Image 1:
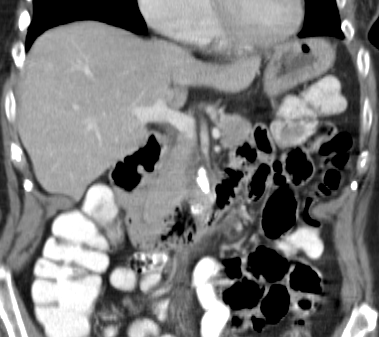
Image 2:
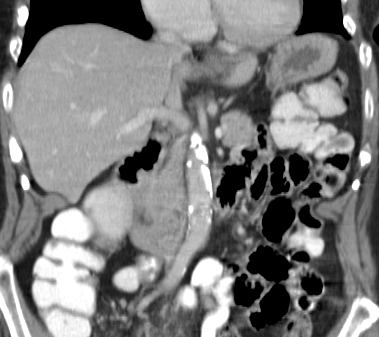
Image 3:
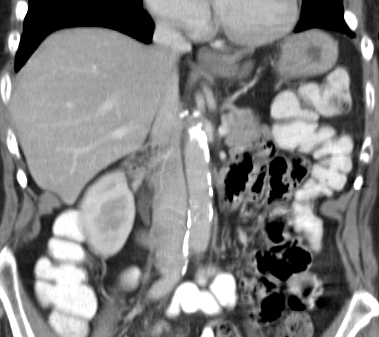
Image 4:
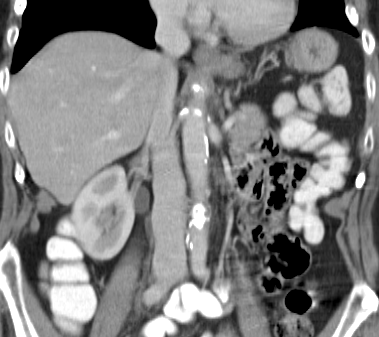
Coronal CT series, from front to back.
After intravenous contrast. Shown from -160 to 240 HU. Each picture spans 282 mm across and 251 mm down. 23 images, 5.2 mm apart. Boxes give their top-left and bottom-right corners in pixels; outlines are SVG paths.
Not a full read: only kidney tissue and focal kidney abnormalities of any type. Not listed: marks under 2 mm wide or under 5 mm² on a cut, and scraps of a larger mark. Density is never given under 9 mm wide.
The right kidney comes into view on image 2. Images 1 to 4: no lesion recorded.
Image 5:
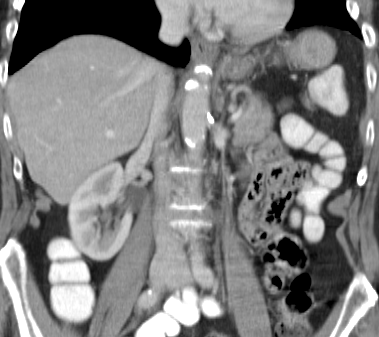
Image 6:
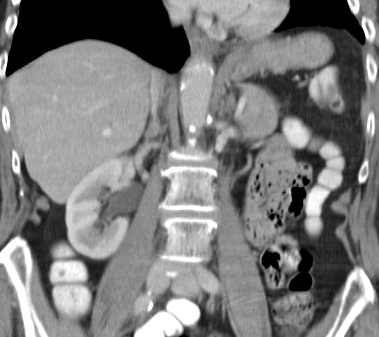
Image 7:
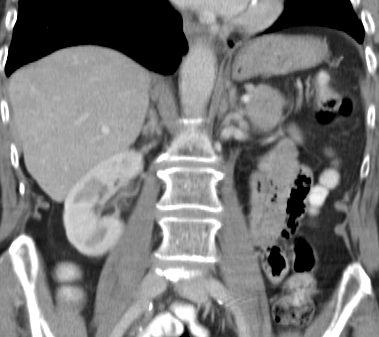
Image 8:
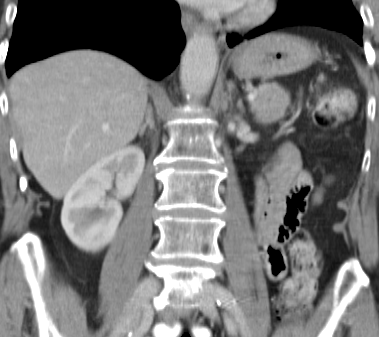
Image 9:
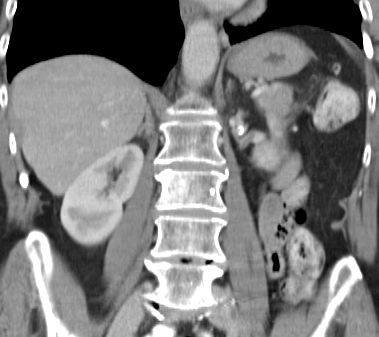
Left kidney: first seen on image 9. On image 6, right kidney x1=64 y1=156 x2=131 y2=261.
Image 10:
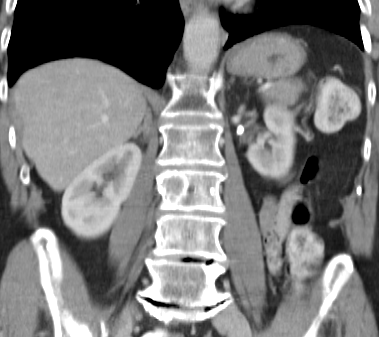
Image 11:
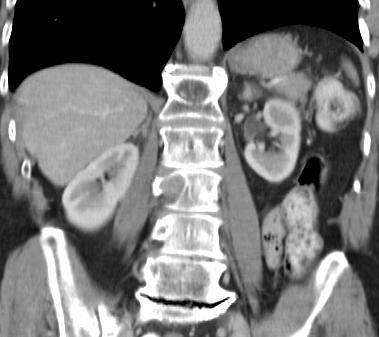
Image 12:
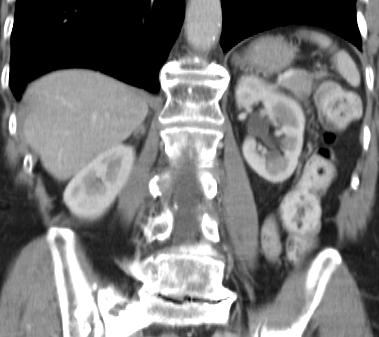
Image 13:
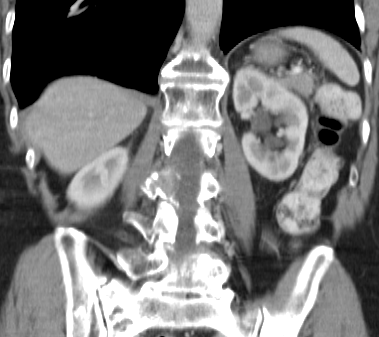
Image 11: right kidney x1=60 y1=141 x2=141 y2=232.
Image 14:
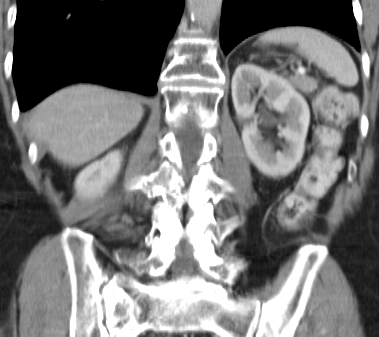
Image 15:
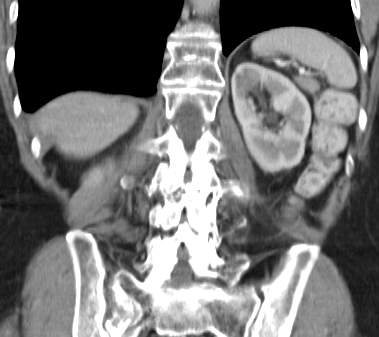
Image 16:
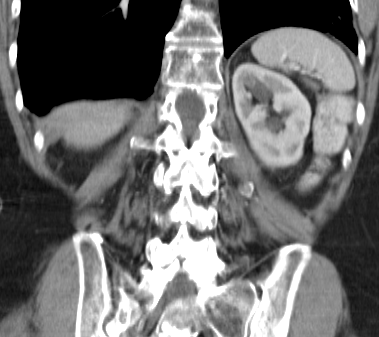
Image 14: right kidney x1=72 y1=149 x2=124 y2=196 and left kidney x1=229 y1=62 x2=312 y2=178. No lesion is marked on images 14 to 16. The right kidney ends on image 15.
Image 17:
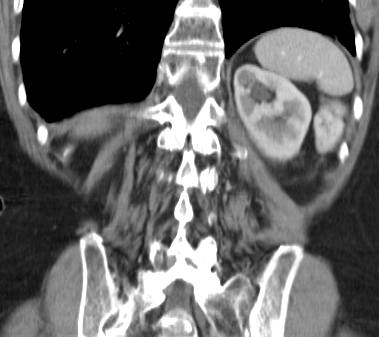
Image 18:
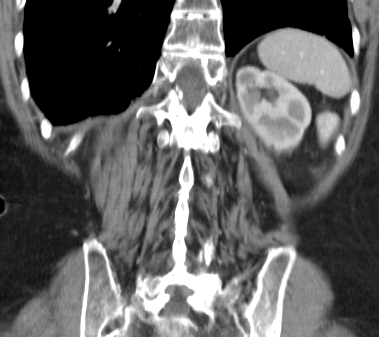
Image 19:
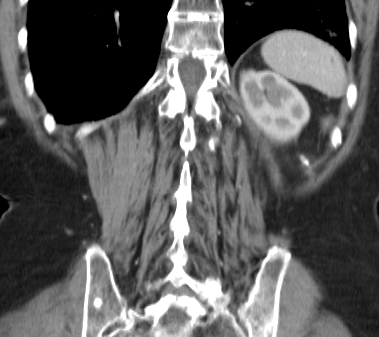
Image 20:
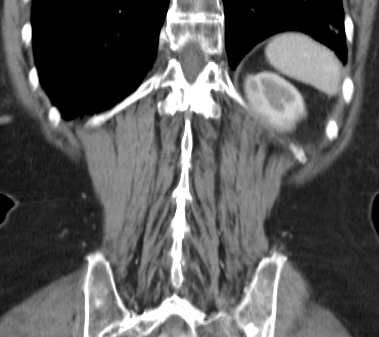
On image 20, left kidney x1=243 y1=69 x2=308 y2=131. Left renal lesion, seen on image 18, x1=269 y1=143 x2=275 y2=150; under 5 mm on this cut. Lesion of the left kidney, posterolateral upper pole, 7 x 5 mm, on images 18 to 19, widest on image 19 at x1=264 y1=75 x2=276 y2=83.
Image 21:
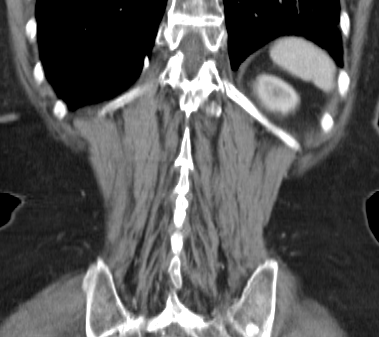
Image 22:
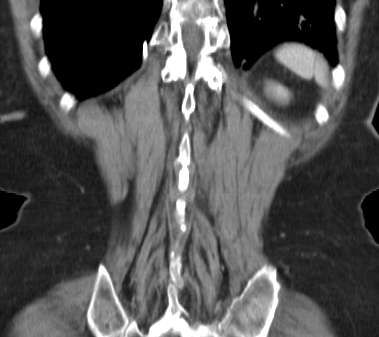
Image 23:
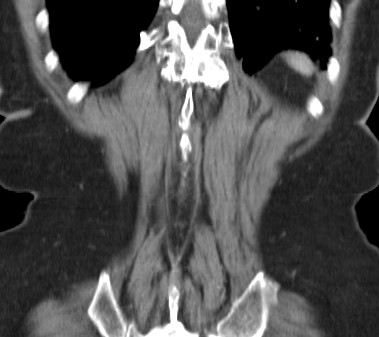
Image 22: left kidney x1=264 y1=79 x2=292 y2=105. Images 21 to 23: no lesion recorded. The left kidney ends on image 22.
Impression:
Right kidney: about 10 cm long, about 130 mL of kidney tissue.
The left kidney measures about 9.5 cm from pole to pole (tissue volume about 130 mL), with two marked lesions.